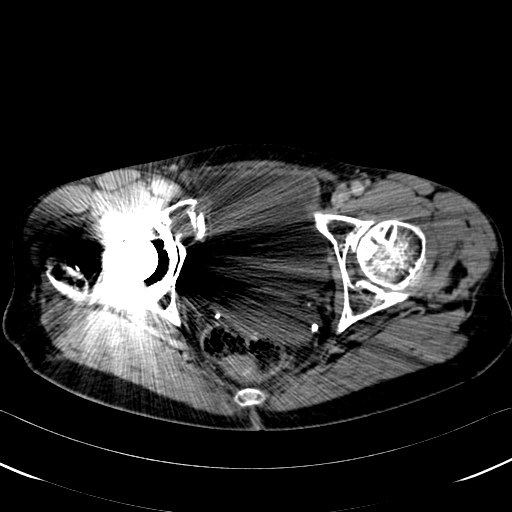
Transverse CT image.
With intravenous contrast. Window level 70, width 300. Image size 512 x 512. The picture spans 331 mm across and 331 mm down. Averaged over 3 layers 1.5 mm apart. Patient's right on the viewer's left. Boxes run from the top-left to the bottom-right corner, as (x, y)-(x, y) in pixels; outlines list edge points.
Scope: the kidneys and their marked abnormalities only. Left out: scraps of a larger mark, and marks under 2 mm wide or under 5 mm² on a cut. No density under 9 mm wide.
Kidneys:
This slice is roughly 10 cm below the level of the kidneys and shows no kidney.